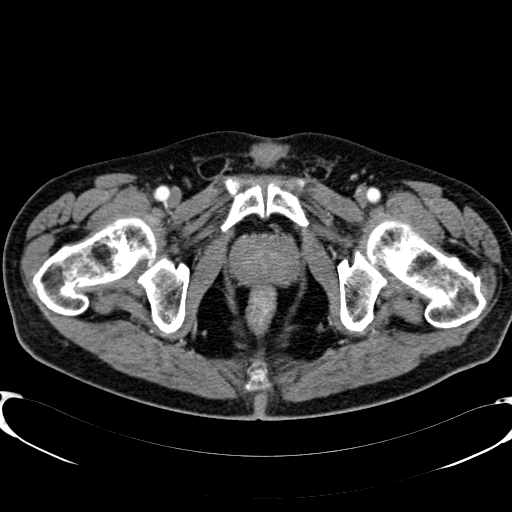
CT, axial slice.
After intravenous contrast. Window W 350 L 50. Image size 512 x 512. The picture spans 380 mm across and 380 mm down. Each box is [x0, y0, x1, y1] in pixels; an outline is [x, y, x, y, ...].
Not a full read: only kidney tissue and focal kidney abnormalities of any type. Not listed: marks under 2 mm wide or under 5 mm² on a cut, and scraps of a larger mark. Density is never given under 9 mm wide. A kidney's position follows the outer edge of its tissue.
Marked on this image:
The slice lies below the level of the kidneys, by roughly 21 cm; no kidney tissue is cut.